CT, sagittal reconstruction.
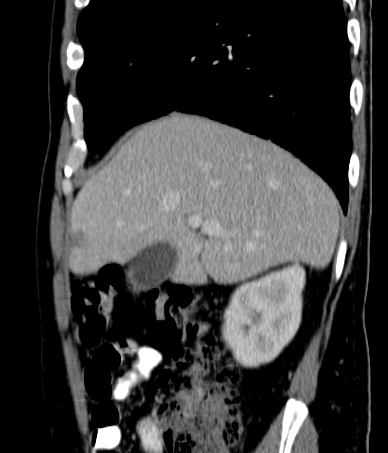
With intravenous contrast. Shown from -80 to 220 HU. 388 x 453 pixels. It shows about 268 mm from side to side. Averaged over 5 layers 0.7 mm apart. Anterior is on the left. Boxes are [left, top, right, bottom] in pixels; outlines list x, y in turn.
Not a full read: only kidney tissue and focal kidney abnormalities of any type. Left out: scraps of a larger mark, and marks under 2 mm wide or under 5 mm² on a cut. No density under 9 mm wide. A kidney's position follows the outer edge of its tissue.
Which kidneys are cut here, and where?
Right kidney tissue: outline [291, 266, 303, 268, 305, 276, 305, 282, 300, 292, 302, 304, 299, 326, 291, 341, 283, 348, 276, 358, 273, 358, 256, 366, 244, 366, 237, 360, 233, 350, 224, 337, 223, 328, 226, 322, 225, 312, 235, 292, 243, 284, 279, 272, 284, 268].
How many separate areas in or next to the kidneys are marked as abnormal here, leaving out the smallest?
One.
- The right kidney has an abnormality of 6 x 4 mm, anterior part, at [242, 324, 251, 335].